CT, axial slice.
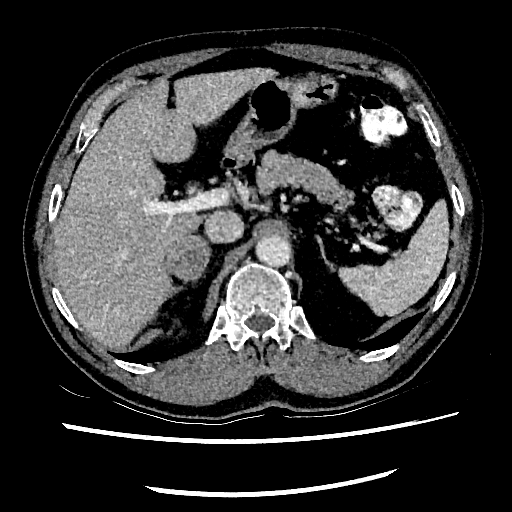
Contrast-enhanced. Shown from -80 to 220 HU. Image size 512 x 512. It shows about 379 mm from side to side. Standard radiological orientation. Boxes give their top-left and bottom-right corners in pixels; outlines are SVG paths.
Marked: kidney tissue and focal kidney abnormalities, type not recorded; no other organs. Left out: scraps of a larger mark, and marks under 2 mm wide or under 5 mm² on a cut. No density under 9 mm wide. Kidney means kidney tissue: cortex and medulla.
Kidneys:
No right kidney tissue is outlined on this cut, only the mass. The left kidney is not seen on this cut.
| Finding and side | Description | Size on this cut | Attenuation | Position |
|---|---|---|---|---|
| mass next to the right kidney | probably arising from the adrenal gland | 34 by 30 mm | about 70 HU inside | outline M194 236L200 239L208 247L210 250V260L204 272L200 276L191 281H185L177 277L169 268L170 248L178 240Z |